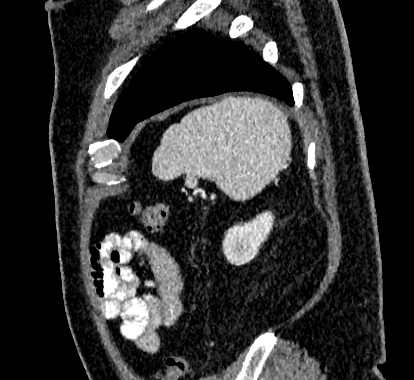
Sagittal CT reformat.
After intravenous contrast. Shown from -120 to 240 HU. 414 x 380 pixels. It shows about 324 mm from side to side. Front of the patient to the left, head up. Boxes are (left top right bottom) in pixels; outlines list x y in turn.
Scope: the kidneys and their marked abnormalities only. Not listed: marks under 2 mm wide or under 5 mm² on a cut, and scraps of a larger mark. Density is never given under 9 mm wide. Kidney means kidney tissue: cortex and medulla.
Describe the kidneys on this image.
The left renal parenchyma is at (223 213 275 266).
The left kidney shows no marked abnormality here.